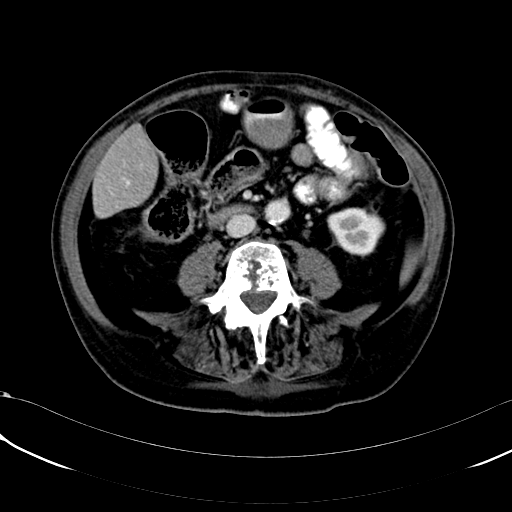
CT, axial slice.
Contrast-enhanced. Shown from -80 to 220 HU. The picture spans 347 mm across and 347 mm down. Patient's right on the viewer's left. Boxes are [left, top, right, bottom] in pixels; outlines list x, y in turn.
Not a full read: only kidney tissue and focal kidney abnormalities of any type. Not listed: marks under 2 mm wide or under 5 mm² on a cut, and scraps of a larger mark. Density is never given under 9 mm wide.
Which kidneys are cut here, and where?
The right kidney ends at about this level. The left renal parenchyma is at [326, 206, 386, 257].
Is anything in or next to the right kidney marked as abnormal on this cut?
No.
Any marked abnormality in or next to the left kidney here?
No. No focal abnormality is recorded in the left kidney on this cut.